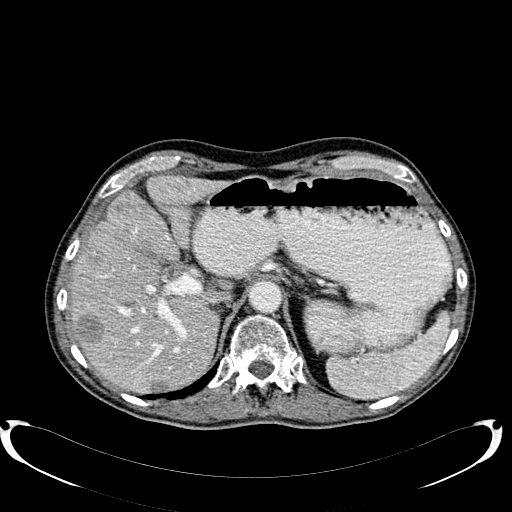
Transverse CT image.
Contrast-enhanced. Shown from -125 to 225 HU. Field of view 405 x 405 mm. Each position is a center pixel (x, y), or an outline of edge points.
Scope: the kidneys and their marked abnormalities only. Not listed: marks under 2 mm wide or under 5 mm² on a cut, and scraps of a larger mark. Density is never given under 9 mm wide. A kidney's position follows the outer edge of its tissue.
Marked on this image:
This slice is less than 3 cm above the level of the kidney and shows no kidney.